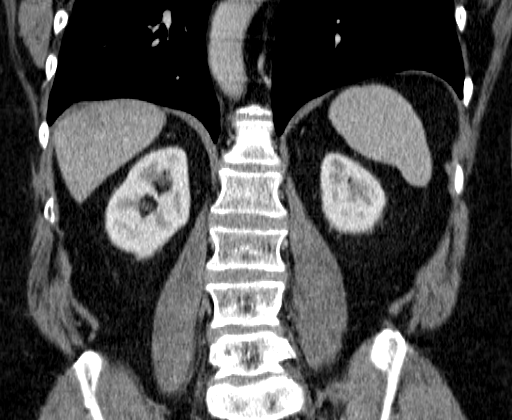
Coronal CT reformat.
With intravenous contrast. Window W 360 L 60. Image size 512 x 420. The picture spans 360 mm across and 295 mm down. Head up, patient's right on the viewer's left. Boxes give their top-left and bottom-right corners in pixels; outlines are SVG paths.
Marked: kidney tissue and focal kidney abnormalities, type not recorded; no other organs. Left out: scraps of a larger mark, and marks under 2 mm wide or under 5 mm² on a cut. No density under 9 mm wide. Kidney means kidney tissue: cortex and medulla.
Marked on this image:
Right kidney tissue: outline M166 147H179L184 150L186 155L190 191L189 215L185 225L178 230L162 247L151 256L146 258H139L136 254L125 251L116 246L112 242L106 228V214L108 205L110 203L111 196L117 188H119L125 181L132 167L141 158L152 150L164 149Z. Left kidney tissue: outline M332 151L344 154L370 171L371 174L378 180V182L383 188L386 199L384 209L380 219L369 231L361 233H349L341 231L334 227L326 217L322 203L321 166L326 154Z.
No focal lesion is recorded in either kidney on this cut.